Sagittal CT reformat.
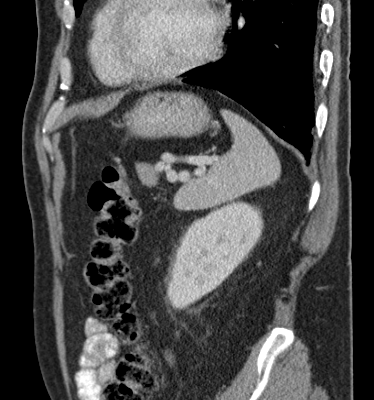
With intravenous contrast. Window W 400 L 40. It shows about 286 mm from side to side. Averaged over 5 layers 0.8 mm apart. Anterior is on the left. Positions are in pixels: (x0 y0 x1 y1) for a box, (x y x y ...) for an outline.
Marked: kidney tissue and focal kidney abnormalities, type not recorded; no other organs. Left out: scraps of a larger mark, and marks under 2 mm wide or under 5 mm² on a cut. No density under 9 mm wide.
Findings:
The left renal parenchyma is at (165 200 265 311).